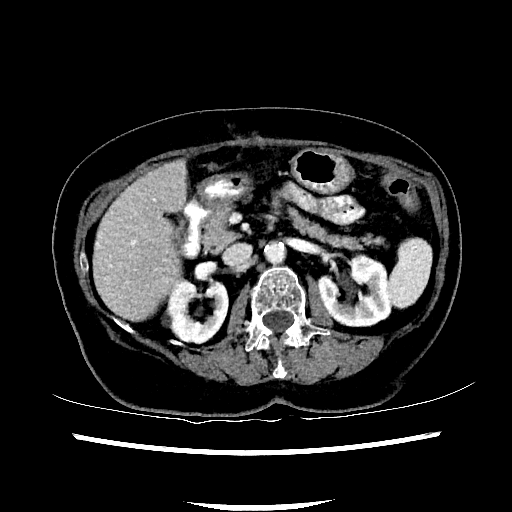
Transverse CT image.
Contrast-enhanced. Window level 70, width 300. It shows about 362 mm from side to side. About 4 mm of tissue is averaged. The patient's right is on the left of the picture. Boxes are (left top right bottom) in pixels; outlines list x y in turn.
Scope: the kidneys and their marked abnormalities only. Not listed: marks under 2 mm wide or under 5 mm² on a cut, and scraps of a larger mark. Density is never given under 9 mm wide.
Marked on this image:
The right renal parenchyma is at (164 279 230 346). Left kidney tissue: (318 254 393 328).
10 x 8 mm lesion of the right kidney, lateral part, at (160 313 174 328).